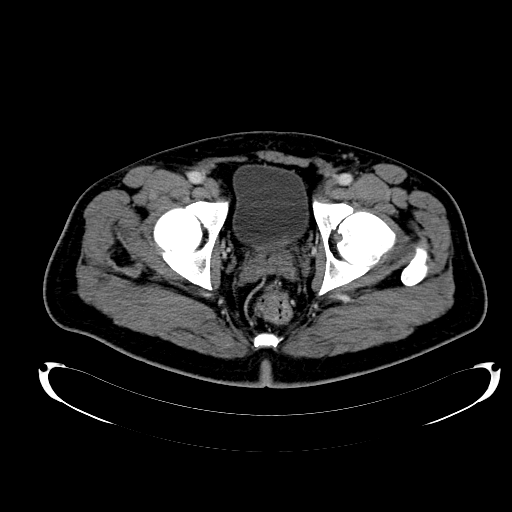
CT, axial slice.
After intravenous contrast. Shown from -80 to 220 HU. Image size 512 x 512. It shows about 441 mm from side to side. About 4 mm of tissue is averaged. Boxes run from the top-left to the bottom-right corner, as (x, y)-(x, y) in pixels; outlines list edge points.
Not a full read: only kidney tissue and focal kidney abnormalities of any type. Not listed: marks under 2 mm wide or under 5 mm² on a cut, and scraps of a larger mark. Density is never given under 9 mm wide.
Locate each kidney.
No kidney is on this slice, which lies roughly 16 cm below the level of the kidneys.
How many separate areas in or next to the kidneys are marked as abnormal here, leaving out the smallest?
None.